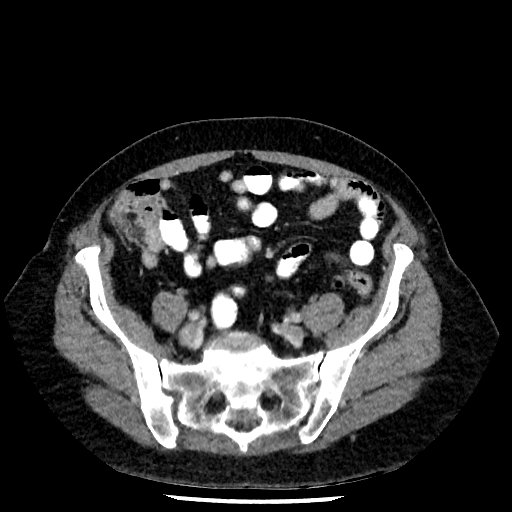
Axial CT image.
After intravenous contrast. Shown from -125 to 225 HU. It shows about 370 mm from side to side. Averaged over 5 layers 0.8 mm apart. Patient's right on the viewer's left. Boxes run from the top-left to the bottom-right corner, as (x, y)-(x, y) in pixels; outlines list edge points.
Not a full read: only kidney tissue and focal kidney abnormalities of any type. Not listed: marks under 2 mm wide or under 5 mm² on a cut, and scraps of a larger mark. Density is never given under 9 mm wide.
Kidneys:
This slice is about 5 cm below the level of the kidneys and shows no kidney.